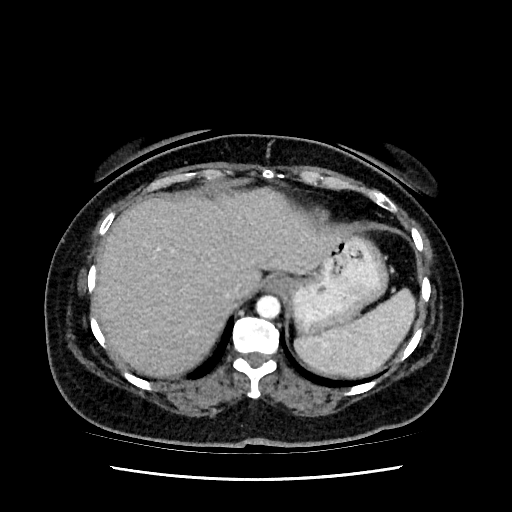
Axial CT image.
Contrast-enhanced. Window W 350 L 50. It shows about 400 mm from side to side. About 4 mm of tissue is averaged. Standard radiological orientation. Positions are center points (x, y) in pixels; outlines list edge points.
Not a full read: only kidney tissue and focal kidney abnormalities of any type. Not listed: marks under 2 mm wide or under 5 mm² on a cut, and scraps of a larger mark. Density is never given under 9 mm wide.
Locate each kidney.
No kidney is on this slice, which lies roughly 3 cm above the level of the kidneys.
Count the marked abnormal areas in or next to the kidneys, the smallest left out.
None.